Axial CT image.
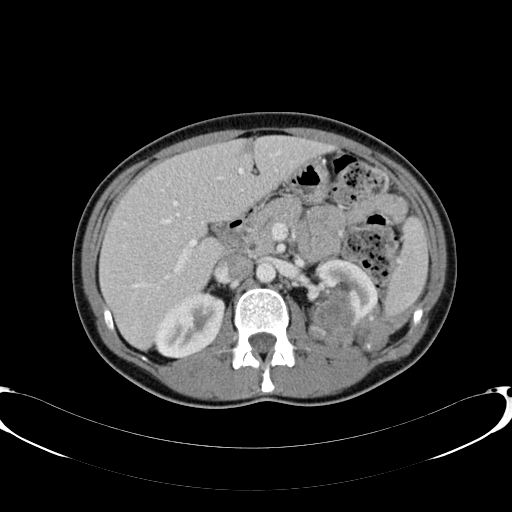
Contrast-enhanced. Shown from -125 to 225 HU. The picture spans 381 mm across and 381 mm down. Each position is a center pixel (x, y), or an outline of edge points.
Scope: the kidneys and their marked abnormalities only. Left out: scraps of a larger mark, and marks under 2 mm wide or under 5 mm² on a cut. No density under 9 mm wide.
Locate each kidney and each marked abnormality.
Right kidney tissue: outline (191, 295) (211, 295) (223, 301) (224, 313) (220, 329) (218, 330) (214, 339) (207, 346) (197, 351) (196, 353) (191, 353) (191, 355) (186, 356) (184, 358) (168, 357) (162, 354) (157, 346) (157, 336) (161, 321) (173, 307), cut through its upper pole. Left kidney tissue: outline (329, 260) (341, 260) (352, 263) (362, 270) (370, 278) (370, 281) (374, 286) (375, 291) (377, 293) (377, 306) (367, 317) (362, 318) (358, 324) (354, 324) (353, 321) (355, 318) (354, 310) (351, 306) (348, 295) (344, 291) (333, 290) (331, 292) (329, 288) (320, 279) (319, 270) (323, 262).
77 mm abnormality of the left kidney, outline (332, 290) (345, 291) (348, 294) (351, 305) (354, 309) (355, 319) (353, 322) (355, 324) (358, 324) (361, 318) (366, 317) (379, 305) (381, 308) (381, 313) (385, 314) (386, 316) (396, 316) (398, 314) (400, 315) (403, 313) (411, 315) (403, 325) (391, 334) (388, 339) (389, 341) (381, 350) (365, 352) (361, 349) (361, 346) (357, 344) (356, 341) (355, 341) (350, 347) (346, 348) (327, 345) (321, 340) (315, 339) (310, 335) (309, 325) (313, 320) (316, 308) (329, 296); mean about 60 HU, lower than the kidney tissue beside it (about 135 HU).
No focal abnormality is marked in the right kidney on this image.